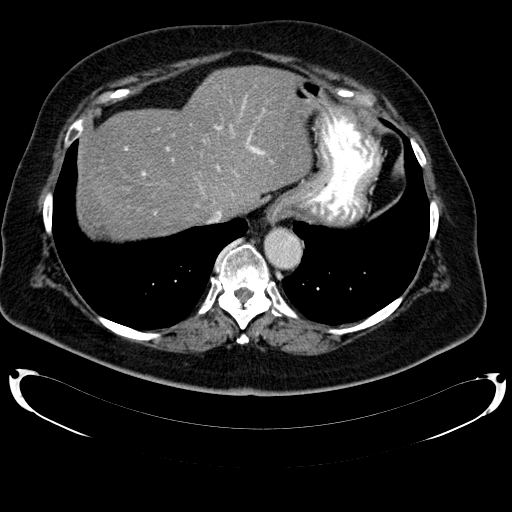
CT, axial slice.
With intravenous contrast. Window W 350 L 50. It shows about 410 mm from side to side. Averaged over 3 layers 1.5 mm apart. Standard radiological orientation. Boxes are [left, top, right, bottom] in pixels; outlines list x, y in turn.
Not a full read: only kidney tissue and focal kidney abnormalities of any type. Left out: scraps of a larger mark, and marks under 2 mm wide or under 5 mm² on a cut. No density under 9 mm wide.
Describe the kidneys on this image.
No kidney is on this slice, which lies about 8 cm above the level of the kidney.